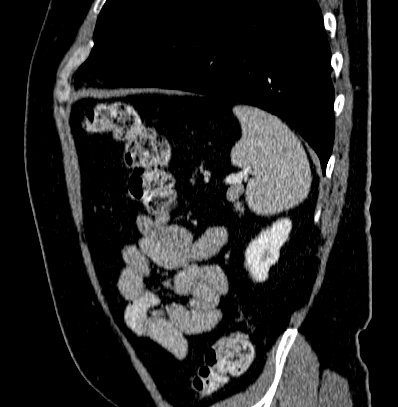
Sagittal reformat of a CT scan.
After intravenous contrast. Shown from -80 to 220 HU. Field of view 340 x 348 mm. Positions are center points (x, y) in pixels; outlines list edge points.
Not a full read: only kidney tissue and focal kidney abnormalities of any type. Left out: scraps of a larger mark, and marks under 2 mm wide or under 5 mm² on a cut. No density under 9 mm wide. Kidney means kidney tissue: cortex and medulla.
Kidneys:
Left kidney tissue: outline (279, 221) (289, 222) (290, 227) (288, 238) (282, 245) (280, 254) (269, 271) (266, 279) (264, 281) (257, 281) (255, 277) (251, 277) (253, 273) (245, 267) (246, 251) (253, 240) (256, 240) (257, 237) (260, 237) (267, 228) (272, 228).
No focal abnormality is marked in the left kidney on this image.